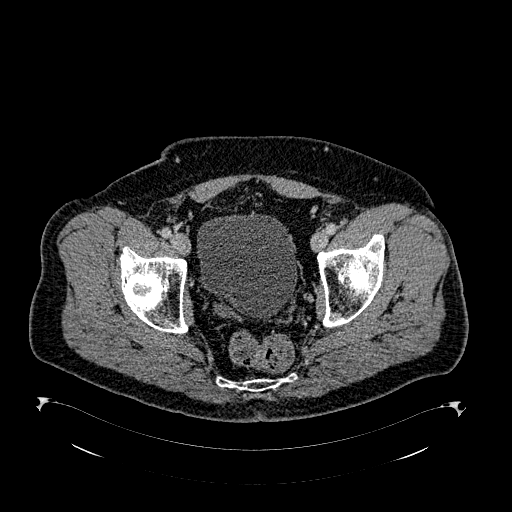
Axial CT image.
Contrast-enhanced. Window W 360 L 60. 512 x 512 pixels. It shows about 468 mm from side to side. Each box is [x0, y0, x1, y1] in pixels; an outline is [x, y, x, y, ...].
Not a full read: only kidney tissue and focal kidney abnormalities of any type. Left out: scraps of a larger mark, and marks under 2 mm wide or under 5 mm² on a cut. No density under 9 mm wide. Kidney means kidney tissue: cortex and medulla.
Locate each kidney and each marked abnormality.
This slice is about 19 cm below the level of the kidneys and shows no kidney.